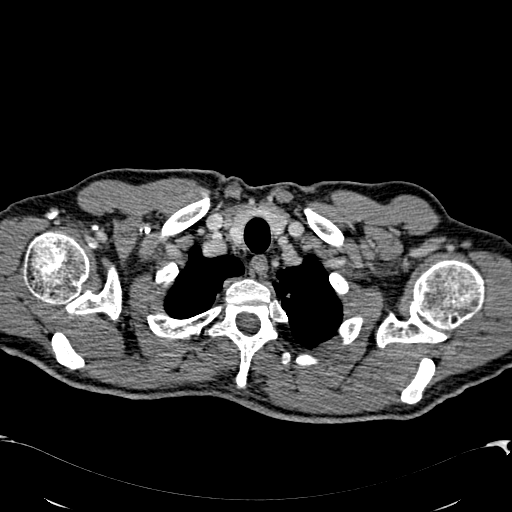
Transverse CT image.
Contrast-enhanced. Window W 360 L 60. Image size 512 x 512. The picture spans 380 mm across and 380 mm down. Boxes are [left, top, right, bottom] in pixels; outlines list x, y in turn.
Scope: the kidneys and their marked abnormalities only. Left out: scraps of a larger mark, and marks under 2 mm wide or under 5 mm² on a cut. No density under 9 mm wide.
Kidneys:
The slice lies above the level of the kidneys, by about 24 cm; no kidney tissue is cut.